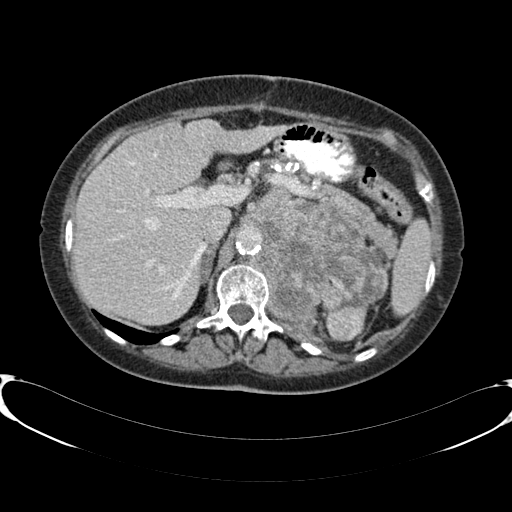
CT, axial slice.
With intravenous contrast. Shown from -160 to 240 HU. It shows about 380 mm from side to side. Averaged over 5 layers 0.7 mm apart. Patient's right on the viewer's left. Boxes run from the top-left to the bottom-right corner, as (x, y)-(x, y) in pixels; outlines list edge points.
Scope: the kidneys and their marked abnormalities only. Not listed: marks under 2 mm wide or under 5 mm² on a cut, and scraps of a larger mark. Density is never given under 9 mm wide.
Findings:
No kidney is on this slice, which lies less than 3 cm above the level of the kidney.